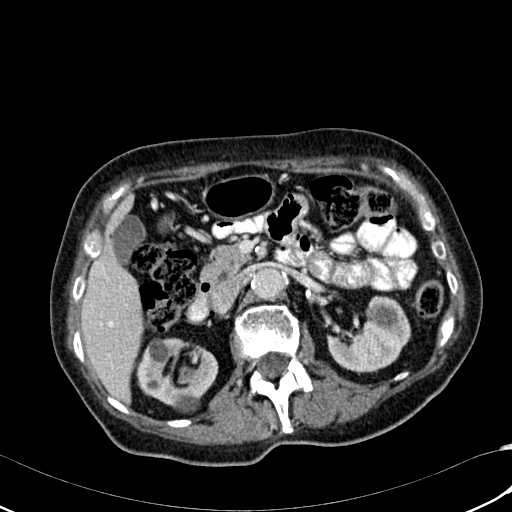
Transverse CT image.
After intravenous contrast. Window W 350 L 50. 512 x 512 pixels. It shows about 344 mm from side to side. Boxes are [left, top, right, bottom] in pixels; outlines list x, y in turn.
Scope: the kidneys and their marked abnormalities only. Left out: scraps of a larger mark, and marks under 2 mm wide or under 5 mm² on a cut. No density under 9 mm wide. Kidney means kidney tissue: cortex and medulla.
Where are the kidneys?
Right kidney tissue: in two parts, outline [147, 349, 150, 351, 151, 357, 155, 361, 165, 364, 164, 374, 170, 377, 171, 384, 178, 389, 187, 389, 191, 385, 191, 378, 193, 372, 201, 364, 200, 362, 202, 353, 208, 350, 211, 352, 211, 355, 218, 363, 218, 373, 215, 377, 214, 383, 207, 389, 207, 391, 202, 395, 199, 400, 187, 395, 183, 396, 175, 405, 174, 408, 169, 405, 166, 405, 154, 399, 149, 394, 147, 394, 141, 388, 140, 381, 138, 380, 138, 371, 140, 370, 140, 365, 143, 361, 143, 356] and [161, 337, 186, 358]. Left kidney tissue: outline [376, 296, 388, 297, 398, 304, 407, 317, 411, 327, 411, 337, 399, 356, 392, 363, 383, 369, 372, 372, 357, 372, 354, 370, 347, 369, 341, 366, 329, 353, 327, 338, 331, 337, 341, 339, 347, 343, 352, 342, 356, 337, 361, 337, 368, 330, 366, 328, 367, 322, 371, 320, 368, 304], at the level of its interpolar region.
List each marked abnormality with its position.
- The right kidney has a focal lesion of 7 mm, lateral part, at [147, 379, 159, 389].
- Focal lesion of the right kidney, anterolateral part, 17 mm, at [148, 338, 170, 364]; about 10 HU inside, near water density.
- Focal lesion of the right kidney, posterior part, 18 mm, at [174, 394, 202, 414]; attenuation near 15 HU, near water density.
- Focal lesion of the left kidney, anterolateral part, 17 mm, at [373, 305, 399, 330]; mean about 25 HU, darker than the nearby kidney tissue (about 120 HU).